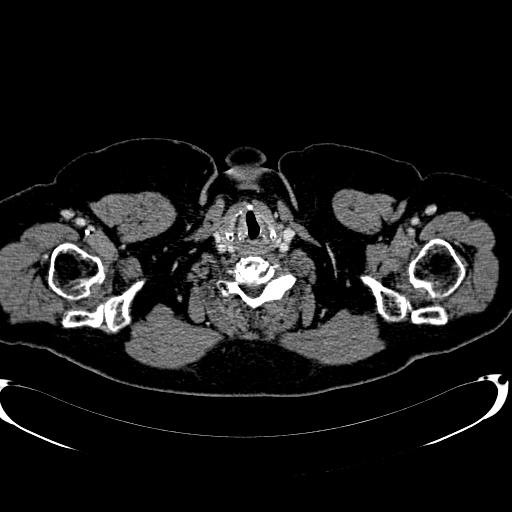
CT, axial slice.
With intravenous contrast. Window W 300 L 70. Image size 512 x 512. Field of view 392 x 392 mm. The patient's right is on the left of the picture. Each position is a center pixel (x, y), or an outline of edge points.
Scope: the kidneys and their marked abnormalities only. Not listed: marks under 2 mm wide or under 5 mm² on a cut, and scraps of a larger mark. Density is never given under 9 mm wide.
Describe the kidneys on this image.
This slice is about 25 cm above the level of the kidneys and shows no kidney.